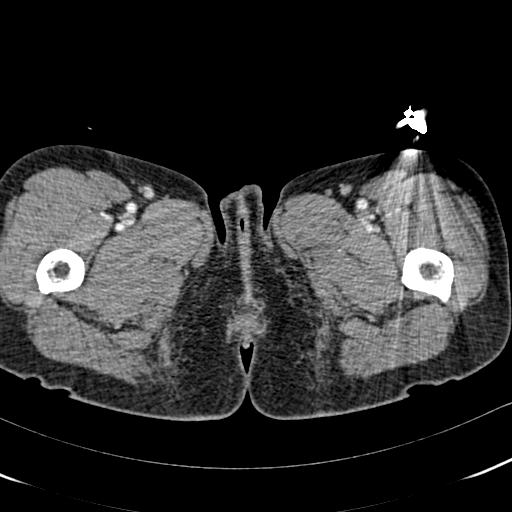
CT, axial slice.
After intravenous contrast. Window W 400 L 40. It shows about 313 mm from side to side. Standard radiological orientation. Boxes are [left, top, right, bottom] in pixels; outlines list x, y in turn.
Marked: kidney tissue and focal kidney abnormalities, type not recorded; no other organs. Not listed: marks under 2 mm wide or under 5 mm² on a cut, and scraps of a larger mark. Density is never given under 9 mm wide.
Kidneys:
The slice lies below the level of the kidneys, by about 24 cm; no kidney tissue is cut.